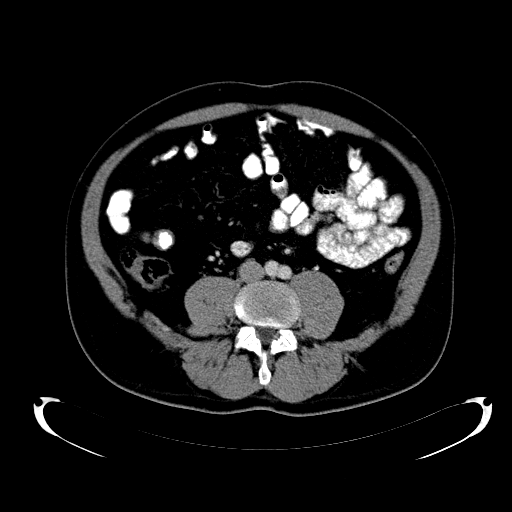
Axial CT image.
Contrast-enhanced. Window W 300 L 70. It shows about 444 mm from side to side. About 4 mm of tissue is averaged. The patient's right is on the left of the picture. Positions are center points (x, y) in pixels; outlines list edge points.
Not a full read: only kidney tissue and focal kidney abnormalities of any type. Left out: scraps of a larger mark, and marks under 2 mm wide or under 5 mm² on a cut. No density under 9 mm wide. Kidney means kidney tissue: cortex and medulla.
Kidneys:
The slice lies below the level of the kidneys, by less than 3 cm; no kidney tissue is cut.